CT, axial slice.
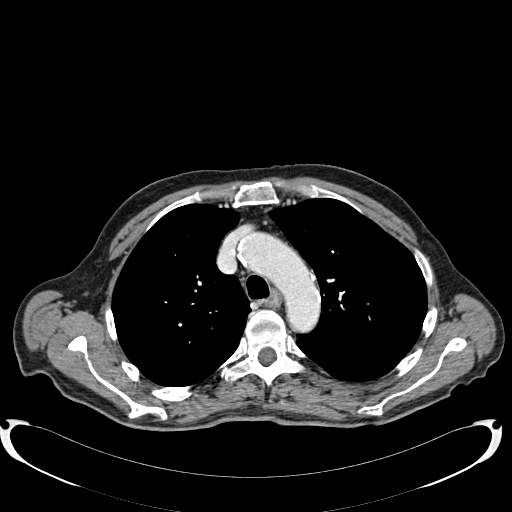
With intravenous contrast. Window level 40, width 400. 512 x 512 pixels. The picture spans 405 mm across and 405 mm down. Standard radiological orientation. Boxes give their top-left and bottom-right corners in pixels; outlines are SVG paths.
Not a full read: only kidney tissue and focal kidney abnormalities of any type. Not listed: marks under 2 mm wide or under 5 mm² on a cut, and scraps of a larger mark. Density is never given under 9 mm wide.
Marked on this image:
This slice is about 22 cm above the level of the kidney and shows no kidney.